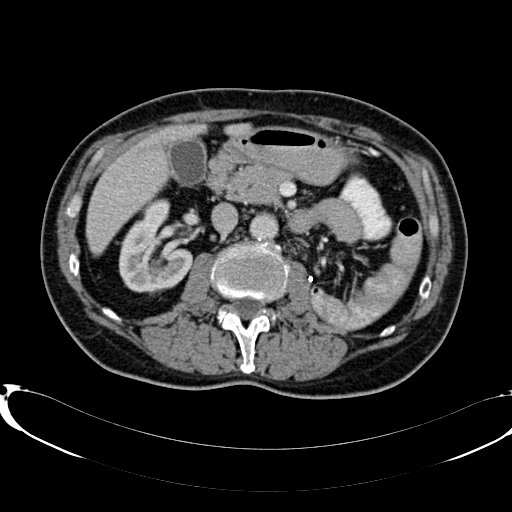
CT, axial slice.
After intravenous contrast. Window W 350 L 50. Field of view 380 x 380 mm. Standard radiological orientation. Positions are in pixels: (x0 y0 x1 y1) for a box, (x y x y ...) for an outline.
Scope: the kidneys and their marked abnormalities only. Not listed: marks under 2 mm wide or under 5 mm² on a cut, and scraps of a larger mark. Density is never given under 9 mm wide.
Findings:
Right kidney tissue: outline (162 199 166 199 168 202 167 218 156 231 154 244 143 256 143 262 149 267 152 267 157 264 163 265 167 263 168 253 174 251 175 249 183 249 184 251 190 252 192 254 192 265 187 274 175 286 163 288 162 290 157 290 154 292 136 292 131 290 125 284 123 277 120 274 121 248 123 247 123 241 132 226 137 221 143 219 144 212 146 211 147 207 156 201 161 201). The left kidney is absent.
The right kidney shows no marked abnormality here.